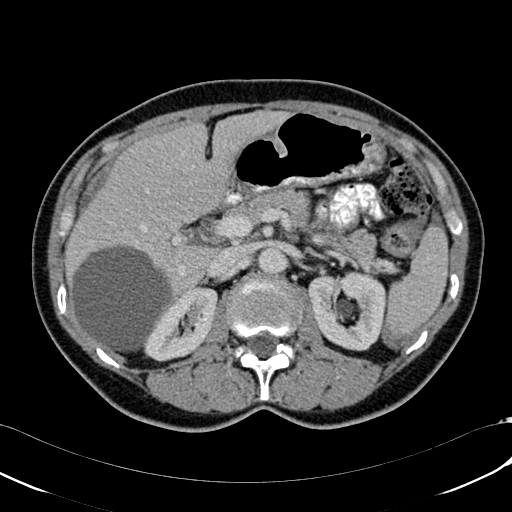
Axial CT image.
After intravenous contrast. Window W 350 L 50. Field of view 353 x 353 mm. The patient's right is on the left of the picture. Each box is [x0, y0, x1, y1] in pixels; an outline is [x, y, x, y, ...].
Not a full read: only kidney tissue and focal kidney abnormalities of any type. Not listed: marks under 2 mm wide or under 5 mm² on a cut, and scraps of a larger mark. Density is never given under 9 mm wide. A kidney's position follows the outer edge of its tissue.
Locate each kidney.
Right kidney tissue: outline [197, 289, 210, 289, 215, 291, 217, 294, 217, 304, 214, 309, 213, 320, 208, 334, 204, 337, 201, 344, 198, 347, 181, 357, 165, 361, 155, 360, 151, 358, 152, 357, 147, 353, 145, 347, 156, 324, 172, 305, 176, 304, 187, 293]; the slice crosses its upper third. Left kidney tissue: outline [349, 273, 362, 273, 371, 276, 377, 282, 382, 284, 387, 293, 384, 303, 383, 320, 378, 337, 373, 345, 365, 350, 345, 349, 328, 339, 323, 334, 321, 328, 318, 326, 316, 322, 315, 312, 310, 301, 309, 285, 316, 279, 330, 277, 338, 286, 331, 301, 332, 312, 334, 316, 337, 318, 337, 320, 344, 327, 354, 327, 356, 322, 361, 317, 361, 305, 356, 298, 346, 297, 344, 290, 340, 288, 340, 283, 343, 280, 343, 278].
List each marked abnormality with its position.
No abnormality is recorded in either kidney on this cut.